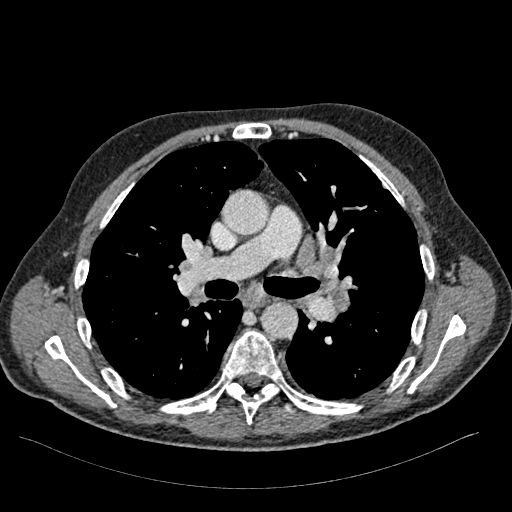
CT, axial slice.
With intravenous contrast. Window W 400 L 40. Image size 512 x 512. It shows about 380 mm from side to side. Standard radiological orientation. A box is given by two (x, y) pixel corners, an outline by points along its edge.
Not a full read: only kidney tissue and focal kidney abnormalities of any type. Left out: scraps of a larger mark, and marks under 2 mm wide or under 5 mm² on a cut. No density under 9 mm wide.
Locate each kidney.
The slice lies above the level of the kidneys, by roughly 16 cm; no kidney tissue is cut.
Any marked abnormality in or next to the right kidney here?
No.
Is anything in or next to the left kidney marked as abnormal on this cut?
No.